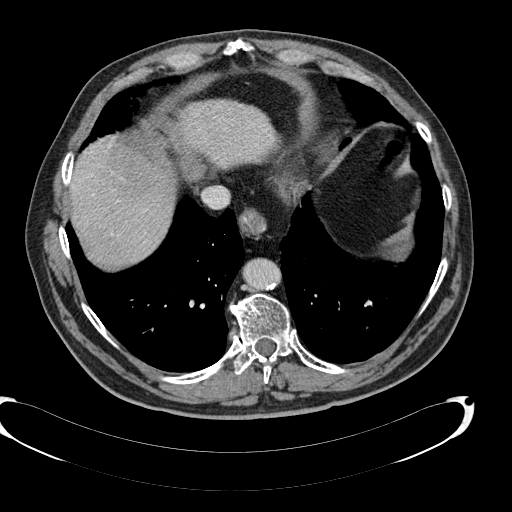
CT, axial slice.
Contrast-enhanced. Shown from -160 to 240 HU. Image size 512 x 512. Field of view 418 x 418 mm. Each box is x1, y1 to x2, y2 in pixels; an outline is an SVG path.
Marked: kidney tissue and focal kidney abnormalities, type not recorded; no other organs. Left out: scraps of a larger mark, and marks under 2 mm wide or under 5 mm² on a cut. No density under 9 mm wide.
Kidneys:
This slice is about 7 cm above the level of the kidneys and shows no kidney.